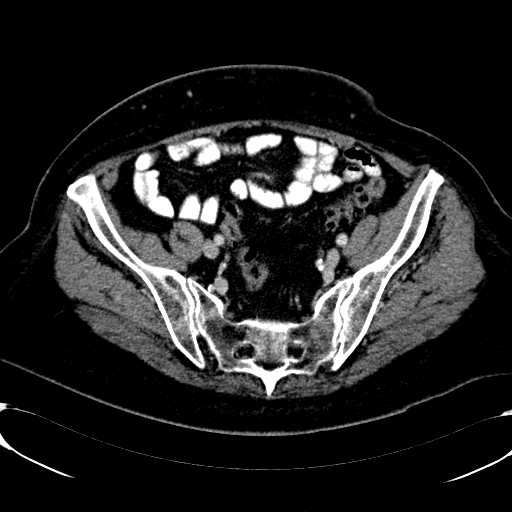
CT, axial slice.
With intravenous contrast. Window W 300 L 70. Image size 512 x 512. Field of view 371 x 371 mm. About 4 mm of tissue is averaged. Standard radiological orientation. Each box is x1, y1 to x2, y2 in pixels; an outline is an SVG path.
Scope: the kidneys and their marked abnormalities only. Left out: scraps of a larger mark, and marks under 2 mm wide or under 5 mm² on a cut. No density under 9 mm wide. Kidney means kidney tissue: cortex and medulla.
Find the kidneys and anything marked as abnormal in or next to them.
No kidney is on this slice, which lies roughly 9 cm below the level of the kidneys.